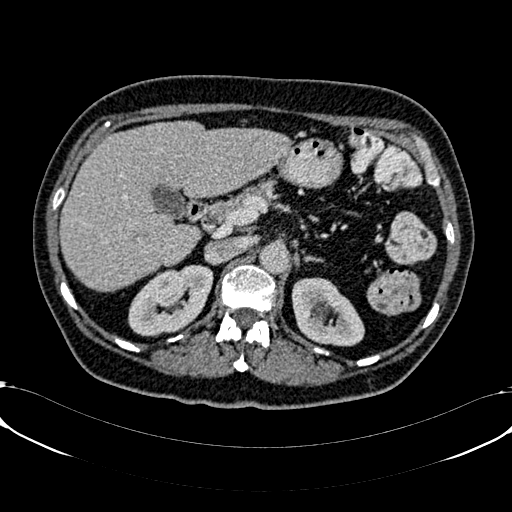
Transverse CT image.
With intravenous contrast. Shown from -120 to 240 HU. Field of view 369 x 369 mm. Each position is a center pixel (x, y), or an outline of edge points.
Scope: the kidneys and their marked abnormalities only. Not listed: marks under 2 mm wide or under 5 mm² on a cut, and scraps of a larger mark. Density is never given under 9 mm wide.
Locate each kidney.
Right kidney tissue: outline (187, 265) (202, 265) (209, 267) (213, 272) (213, 285) (207, 298) (206, 304) (200, 314) (186, 327) (174, 332) (163, 332) (156, 336) (144, 336) (135, 332) (130, 327) (128, 317) (131, 300) (158, 274) (167, 270) (179, 271). Left kidney tissue: outline (310, 278) (321, 278) (333, 283) (339, 291) (339, 293) (346, 297) (356, 309) (365, 327) (364, 336) (359, 343) (353, 346) (332, 346) (328, 344) (326, 345) (317, 343) (303, 334) (298, 327) (295, 319) (292, 303) (292, 291) (293, 286) (297, 281) (301, 279), cut through its upper pole.
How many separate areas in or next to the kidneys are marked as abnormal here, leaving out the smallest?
None to list on this cut.
The left kidney shows no marked lesion here.